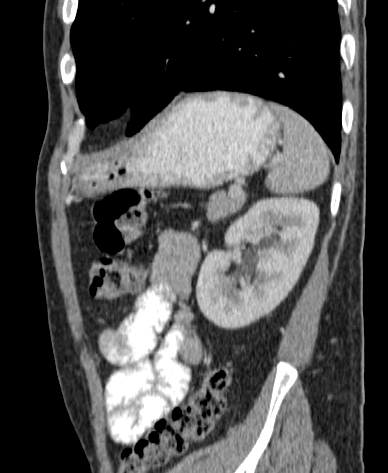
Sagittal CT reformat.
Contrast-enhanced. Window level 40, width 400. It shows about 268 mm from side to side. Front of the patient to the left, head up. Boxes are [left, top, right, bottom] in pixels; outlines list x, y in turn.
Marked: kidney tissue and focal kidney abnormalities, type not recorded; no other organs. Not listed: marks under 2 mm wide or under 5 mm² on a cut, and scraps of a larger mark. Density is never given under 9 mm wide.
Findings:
Left kidney tissue: outline [275, 197, 289, 197, 294, 200, 308, 200, 315, 206, 317, 206, 319, 209, 320, 219, 318, 229, 315, 233, 314, 245, 308, 257, 307, 264, 303, 268, 298, 277, 295, 286, 275, 308, 267, 314, 258, 317, 252, 323, 242, 328, 233, 328, 228, 330, 214, 323, 205, 314, 198, 304, 198, 296, 196, 290, 200, 271, 208, 254, 212, 250, 220, 249, 225, 252, 229, 252, 229, 264, 225, 268, 223, 273, 227, 278, 239, 278, 233, 281, 234, 285, 239, 291, 241, 289, 242, 280, 251, 280, 263, 273, 264, 270, 261, 265, 260, 254, 267, 247, 276, 245, 280, 236, 275, 232, 265, 232, 262, 229, 257, 232, 252, 232, 250, 230, 241, 230, 239, 232, 237, 244, 228, 245, 228, 228, 236, 221, 238, 221, 241, 217, 243, 217, 260, 200, 270, 200].
The left kidney shows no marked lesion here.